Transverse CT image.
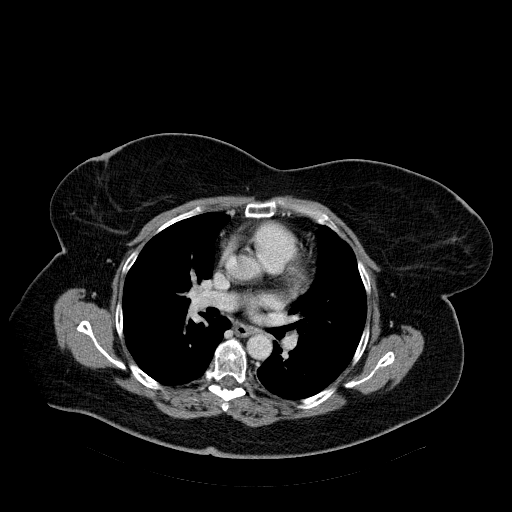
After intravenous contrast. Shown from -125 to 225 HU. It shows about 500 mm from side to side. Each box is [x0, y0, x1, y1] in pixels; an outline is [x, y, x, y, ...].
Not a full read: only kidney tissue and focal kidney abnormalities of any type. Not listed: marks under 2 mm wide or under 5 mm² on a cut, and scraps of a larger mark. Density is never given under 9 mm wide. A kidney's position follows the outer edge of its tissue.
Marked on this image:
The slice lies above the level of the kidneys, by about 15 cm; no kidney tissue is cut.